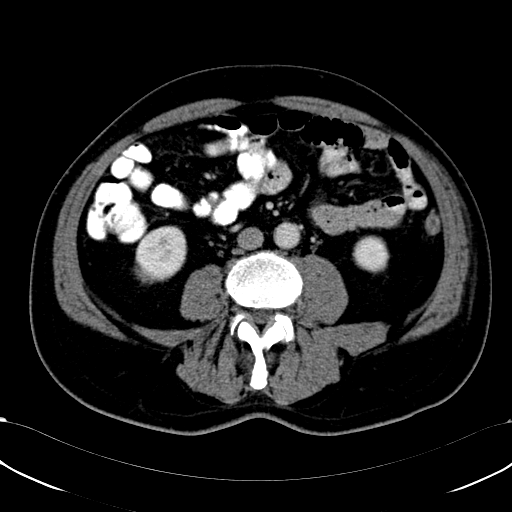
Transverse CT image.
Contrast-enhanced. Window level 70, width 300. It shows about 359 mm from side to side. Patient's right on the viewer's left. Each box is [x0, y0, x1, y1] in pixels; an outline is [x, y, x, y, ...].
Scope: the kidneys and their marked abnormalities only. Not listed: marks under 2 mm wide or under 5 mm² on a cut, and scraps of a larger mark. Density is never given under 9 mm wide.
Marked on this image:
Right kidney tissue: [133, 225, 189, 283], cut through its lower pole. The left renal parenchyma is at [352, 235, 391, 274], at the level of its lower pole.
The left kidney shows no marked focal abnormality here.